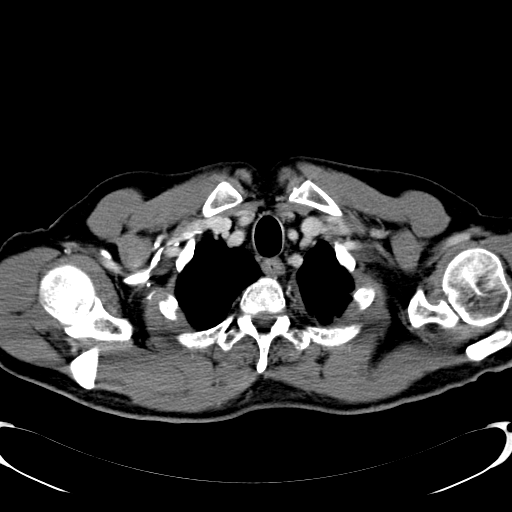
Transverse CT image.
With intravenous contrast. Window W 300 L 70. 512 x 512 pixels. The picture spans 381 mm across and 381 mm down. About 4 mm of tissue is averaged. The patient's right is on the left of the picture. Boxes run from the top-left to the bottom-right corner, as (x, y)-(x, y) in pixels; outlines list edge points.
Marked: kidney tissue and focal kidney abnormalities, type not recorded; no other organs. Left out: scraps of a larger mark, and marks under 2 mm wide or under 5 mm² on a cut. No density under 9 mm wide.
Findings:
The slice lies above the level of the kidneys, by about 26 cm; no kidney tissue is cut.